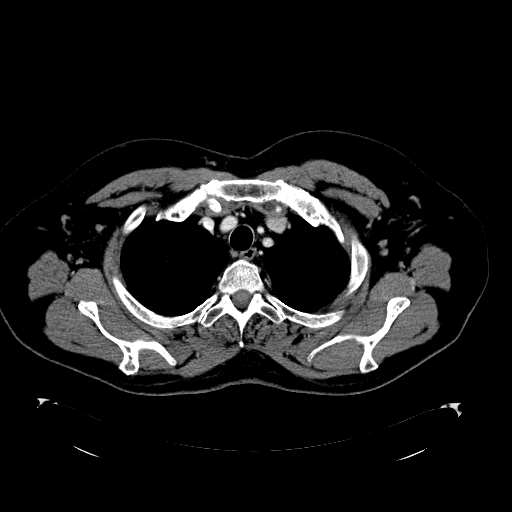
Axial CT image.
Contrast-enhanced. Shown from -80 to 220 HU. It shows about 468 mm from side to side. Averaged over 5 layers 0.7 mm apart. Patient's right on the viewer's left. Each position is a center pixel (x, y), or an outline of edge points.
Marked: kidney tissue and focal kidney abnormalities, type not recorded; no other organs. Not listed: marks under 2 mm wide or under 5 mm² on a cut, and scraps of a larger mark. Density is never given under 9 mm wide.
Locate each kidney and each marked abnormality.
This slice is roughly 23 cm above the level of the kidneys and shows no kidney.